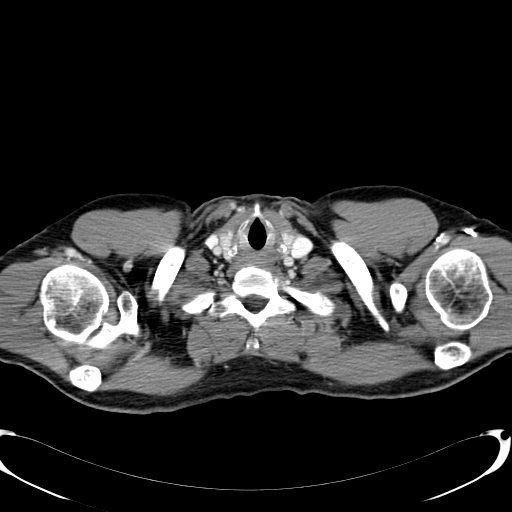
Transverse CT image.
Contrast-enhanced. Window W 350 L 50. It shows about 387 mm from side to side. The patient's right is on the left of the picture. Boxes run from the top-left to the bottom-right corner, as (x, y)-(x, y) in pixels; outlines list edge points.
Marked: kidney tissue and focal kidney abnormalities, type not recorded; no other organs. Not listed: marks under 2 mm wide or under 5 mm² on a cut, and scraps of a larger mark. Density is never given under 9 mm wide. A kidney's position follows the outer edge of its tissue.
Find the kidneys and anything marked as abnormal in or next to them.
The slice lies above the level of the kidney, by roughly 26 cm; no kidney tissue is cut.